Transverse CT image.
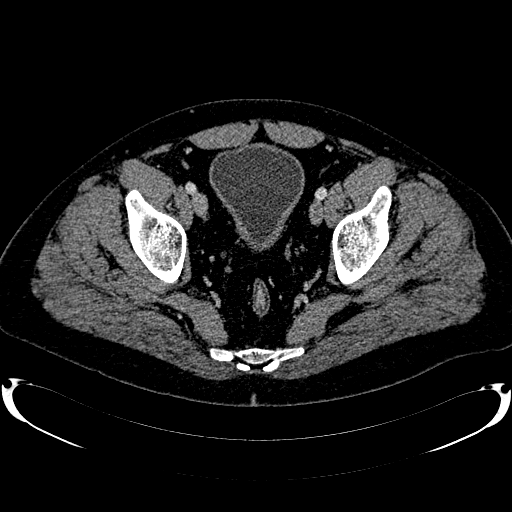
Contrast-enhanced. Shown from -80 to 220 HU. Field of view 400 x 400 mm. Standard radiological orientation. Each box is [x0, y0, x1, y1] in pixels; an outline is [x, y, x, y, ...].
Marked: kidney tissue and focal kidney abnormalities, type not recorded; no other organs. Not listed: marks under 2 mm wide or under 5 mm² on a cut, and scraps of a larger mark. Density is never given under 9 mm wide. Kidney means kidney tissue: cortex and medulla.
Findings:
The slice lies below the level of the kidneys, by about 15 cm; no kidney tissue is cut.